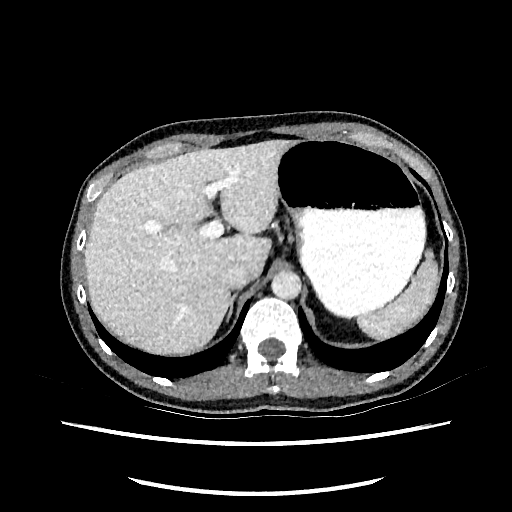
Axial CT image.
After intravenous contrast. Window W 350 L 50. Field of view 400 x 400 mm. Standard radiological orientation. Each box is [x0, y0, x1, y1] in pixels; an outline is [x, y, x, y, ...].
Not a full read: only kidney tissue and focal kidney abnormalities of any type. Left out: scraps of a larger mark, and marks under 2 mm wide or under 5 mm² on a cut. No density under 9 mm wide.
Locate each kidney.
The slice lies above the level of the kidneys, by less than 3 cm; no kidney tissue is cut.
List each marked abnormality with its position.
None.